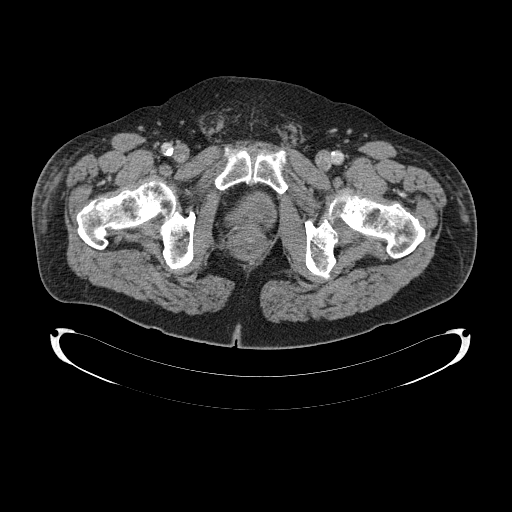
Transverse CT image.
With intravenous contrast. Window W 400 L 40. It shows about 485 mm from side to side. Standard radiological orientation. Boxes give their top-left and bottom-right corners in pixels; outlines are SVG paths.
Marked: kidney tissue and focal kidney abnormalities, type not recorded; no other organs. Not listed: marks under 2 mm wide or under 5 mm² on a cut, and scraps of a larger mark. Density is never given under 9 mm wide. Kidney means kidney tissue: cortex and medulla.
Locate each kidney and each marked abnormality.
The slice lies below the level of the kidneys, by roughly 18 cm; no kidney tissue is cut.